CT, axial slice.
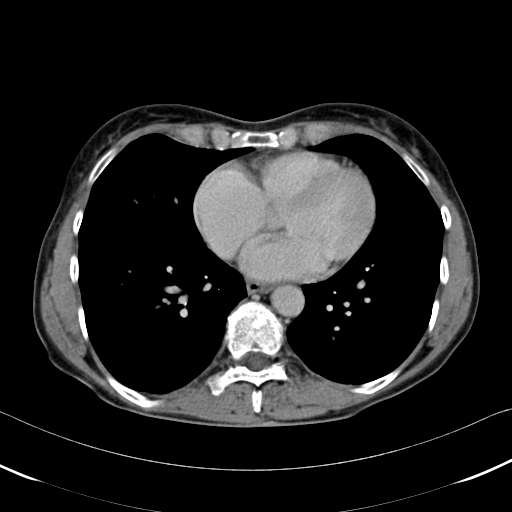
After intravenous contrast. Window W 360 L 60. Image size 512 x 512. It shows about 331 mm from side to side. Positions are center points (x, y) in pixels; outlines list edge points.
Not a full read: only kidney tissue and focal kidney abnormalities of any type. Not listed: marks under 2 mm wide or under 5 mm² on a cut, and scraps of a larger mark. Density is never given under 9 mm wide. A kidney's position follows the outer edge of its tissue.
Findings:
No kidney is on this slice, which lies roughly 9 cm above the level of the kidneys.